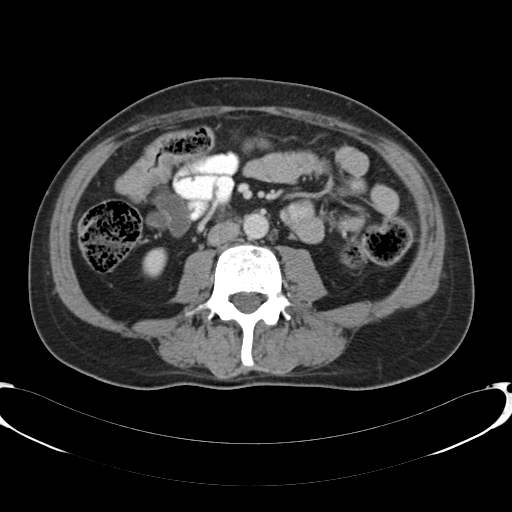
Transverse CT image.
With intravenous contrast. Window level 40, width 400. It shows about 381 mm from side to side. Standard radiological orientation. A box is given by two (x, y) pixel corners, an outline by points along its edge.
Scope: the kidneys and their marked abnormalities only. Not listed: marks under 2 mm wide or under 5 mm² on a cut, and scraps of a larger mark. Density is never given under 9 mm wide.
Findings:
The right renal parenchyma is at (142, 245)-(169, 279); the slice crosses its lower pole. The left kidney is not seen on this cut.
No abnormality is recorded in the right kidney on this cut.